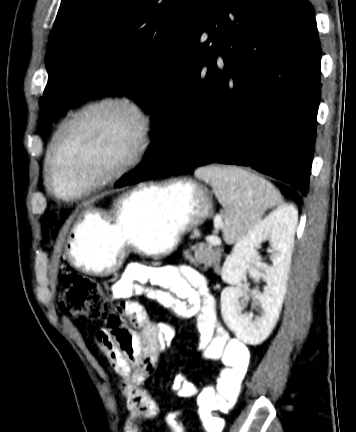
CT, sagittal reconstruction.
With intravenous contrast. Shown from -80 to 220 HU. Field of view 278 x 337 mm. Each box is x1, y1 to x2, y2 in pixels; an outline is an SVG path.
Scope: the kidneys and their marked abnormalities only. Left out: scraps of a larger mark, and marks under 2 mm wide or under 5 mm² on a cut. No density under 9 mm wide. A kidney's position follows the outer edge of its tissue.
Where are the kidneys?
The left renal parenchyma is at x1=218 y1=203 x2=300 y2=348.
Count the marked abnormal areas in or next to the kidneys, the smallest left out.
None.
The left kidney shows no marked lesion here.